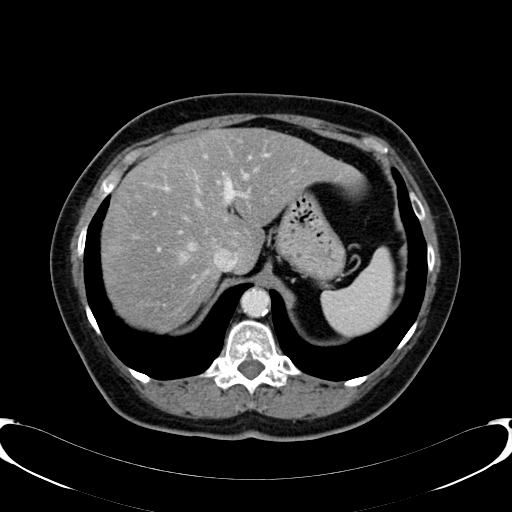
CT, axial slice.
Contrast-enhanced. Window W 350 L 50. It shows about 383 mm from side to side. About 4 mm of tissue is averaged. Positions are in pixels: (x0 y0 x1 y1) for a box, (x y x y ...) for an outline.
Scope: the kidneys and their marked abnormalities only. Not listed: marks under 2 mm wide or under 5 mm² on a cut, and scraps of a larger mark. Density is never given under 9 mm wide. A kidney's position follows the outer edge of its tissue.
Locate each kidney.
The slice lies above the level of the kidneys, by less than 3 cm; no kidney tissue is cut.
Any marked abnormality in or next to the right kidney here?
No.
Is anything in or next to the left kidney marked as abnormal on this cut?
No.